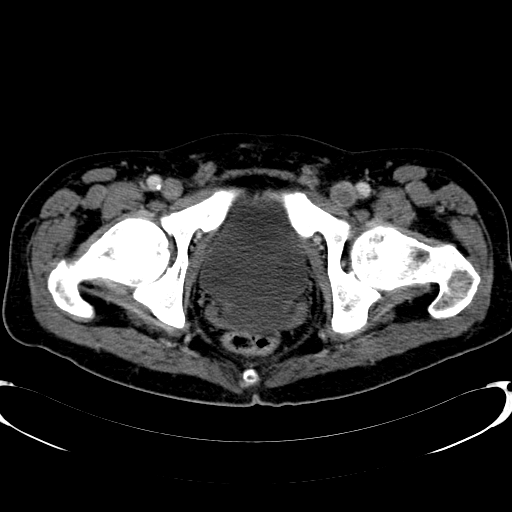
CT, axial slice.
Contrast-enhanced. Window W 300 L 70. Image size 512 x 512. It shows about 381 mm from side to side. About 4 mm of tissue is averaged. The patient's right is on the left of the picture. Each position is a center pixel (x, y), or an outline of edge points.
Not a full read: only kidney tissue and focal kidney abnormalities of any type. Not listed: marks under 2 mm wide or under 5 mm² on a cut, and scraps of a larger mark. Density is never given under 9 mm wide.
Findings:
This slice is roughly 20 cm below the level of the kidneys and shows no kidney.